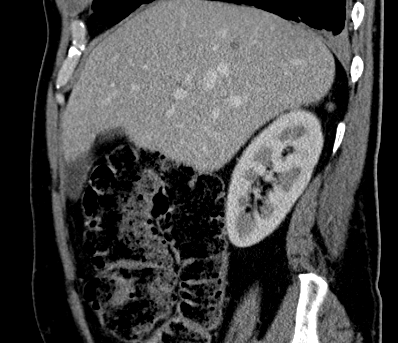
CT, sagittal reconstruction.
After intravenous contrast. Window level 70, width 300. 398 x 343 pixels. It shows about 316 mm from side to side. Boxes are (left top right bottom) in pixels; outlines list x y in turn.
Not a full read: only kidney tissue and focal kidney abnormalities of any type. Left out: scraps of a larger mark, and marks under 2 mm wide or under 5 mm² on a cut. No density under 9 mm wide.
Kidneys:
The right renal parenchyma is at (223 109 326 250).
The right kidney shows no marked focal lesion here.